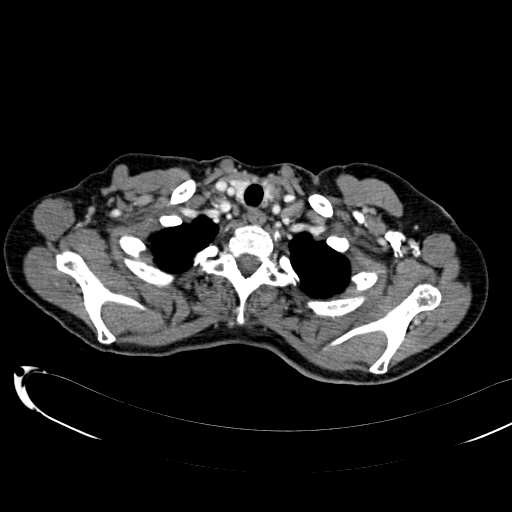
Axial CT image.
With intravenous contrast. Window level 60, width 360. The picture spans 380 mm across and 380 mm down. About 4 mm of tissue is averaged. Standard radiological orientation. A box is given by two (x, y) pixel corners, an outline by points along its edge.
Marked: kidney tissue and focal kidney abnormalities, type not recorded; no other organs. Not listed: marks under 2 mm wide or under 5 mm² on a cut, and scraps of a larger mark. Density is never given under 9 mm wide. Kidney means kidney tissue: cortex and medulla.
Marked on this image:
No kidney is on this slice, which lies about 23 cm above the level of the kidneys.